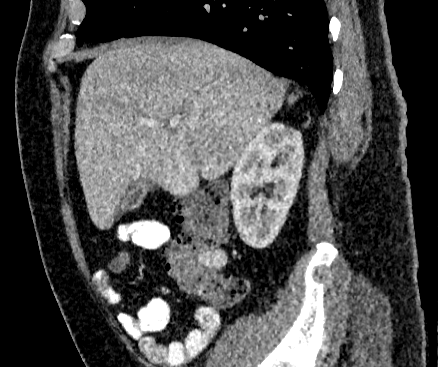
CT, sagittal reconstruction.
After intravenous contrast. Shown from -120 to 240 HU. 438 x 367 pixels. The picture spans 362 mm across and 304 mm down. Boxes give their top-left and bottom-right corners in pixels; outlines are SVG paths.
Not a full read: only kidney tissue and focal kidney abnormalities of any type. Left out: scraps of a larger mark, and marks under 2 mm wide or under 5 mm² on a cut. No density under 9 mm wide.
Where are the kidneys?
The right renal parenchyma is at x1=229 y1=120 x2=306 y2=251.
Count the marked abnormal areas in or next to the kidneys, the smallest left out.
None.
No lesion is recorded in the right kidney on this cut.